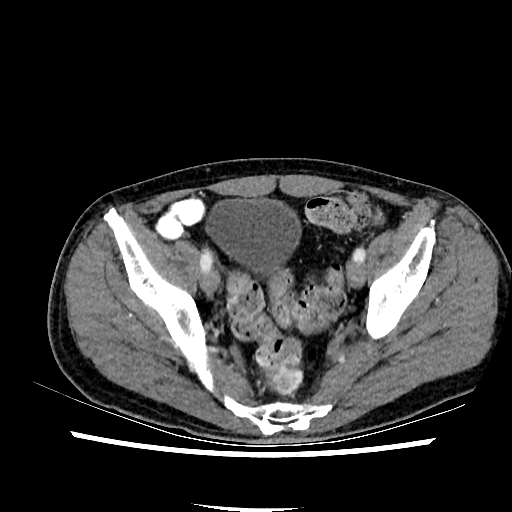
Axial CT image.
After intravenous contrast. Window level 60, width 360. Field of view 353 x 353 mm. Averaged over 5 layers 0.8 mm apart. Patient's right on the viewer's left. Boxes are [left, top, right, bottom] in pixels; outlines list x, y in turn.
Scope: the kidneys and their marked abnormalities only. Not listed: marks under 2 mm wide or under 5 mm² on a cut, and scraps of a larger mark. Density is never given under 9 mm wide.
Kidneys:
This slice is about 13 cm below the level of the kidneys and shows no kidney.